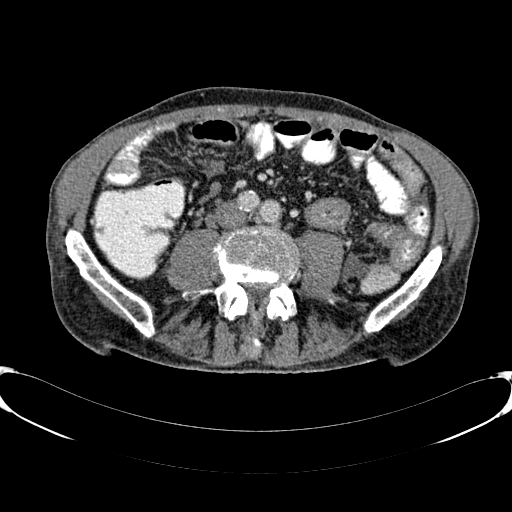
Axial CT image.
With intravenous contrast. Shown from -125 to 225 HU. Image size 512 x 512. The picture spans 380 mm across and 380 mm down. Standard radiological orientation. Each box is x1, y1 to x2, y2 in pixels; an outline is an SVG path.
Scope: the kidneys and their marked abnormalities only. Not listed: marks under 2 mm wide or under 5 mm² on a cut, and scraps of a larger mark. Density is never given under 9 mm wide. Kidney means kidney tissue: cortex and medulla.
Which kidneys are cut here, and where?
This slice is roughly 5 cm below the level of the kidneys and shows no kidney.
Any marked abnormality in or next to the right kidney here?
No.
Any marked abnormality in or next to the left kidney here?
No.